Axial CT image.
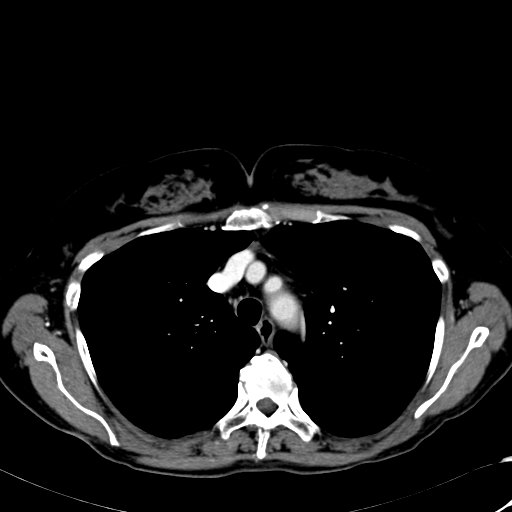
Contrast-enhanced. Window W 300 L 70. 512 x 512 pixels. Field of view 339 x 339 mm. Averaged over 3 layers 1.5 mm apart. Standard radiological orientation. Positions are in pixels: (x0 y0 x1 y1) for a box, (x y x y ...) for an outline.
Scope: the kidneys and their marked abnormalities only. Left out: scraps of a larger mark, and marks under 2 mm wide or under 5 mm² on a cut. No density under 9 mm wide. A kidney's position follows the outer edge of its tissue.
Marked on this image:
No kidney is on this slice, which lies roughly 19 cm above the level of the kidney.